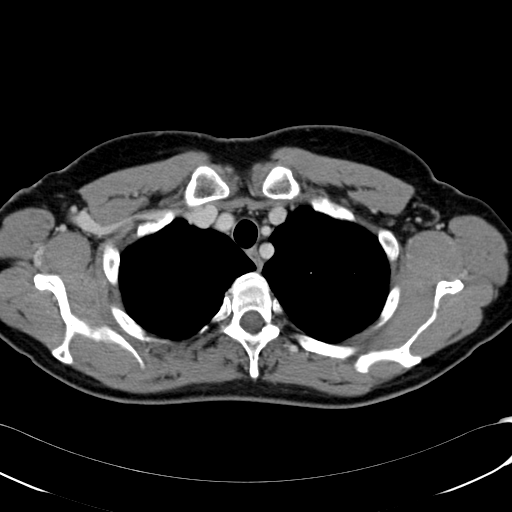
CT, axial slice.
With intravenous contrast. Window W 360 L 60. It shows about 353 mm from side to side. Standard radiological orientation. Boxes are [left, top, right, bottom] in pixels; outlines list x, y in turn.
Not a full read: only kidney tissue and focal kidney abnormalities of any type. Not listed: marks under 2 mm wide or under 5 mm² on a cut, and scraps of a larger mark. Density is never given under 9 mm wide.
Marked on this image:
This slice is roughly 23 cm above the level of the kidneys and shows no kidney.